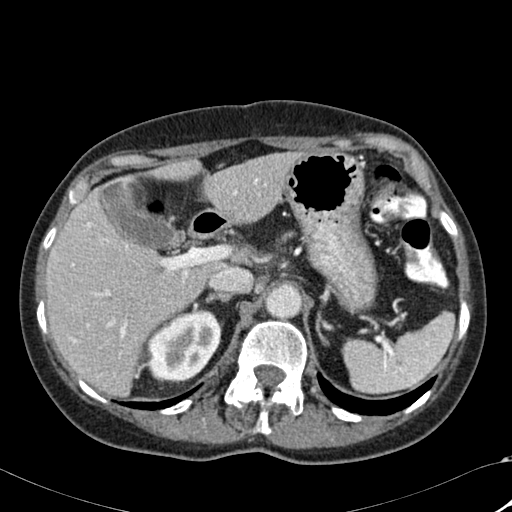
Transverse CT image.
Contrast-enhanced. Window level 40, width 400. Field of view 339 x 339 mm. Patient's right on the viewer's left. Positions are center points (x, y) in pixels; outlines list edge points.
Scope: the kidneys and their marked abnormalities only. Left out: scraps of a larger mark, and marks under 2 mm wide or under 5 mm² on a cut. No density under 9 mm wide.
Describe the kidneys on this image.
Right kidney tissue: outline (200, 311) (207, 311) (212, 314) (219, 324) (220, 342) (215, 352) (210, 357) (203, 369) (188, 379) (181, 381) (171, 381) (157, 377) (150, 370) (149, 365) (149, 362) (154, 358) (153, 354) (148, 346) (151, 339) (163, 327) (177, 318) (193, 312), at the level of its upper pole. The left kidney is not seen on this cut.
- 9 x 6 mm abnormality of the right kidney, lateral part, at center (149, 356).